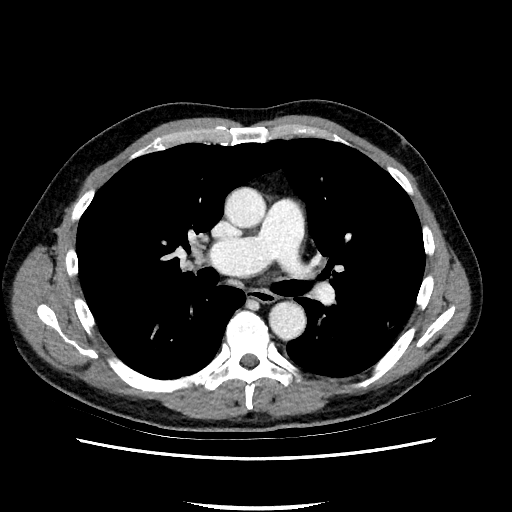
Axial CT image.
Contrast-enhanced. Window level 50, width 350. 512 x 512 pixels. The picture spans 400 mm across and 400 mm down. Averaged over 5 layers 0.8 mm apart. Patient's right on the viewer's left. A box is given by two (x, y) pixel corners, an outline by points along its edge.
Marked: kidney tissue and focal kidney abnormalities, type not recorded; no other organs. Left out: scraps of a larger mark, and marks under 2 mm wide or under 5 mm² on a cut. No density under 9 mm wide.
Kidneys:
No kidney is on this slice, which lies about 15 cm above the level of the kidneys.